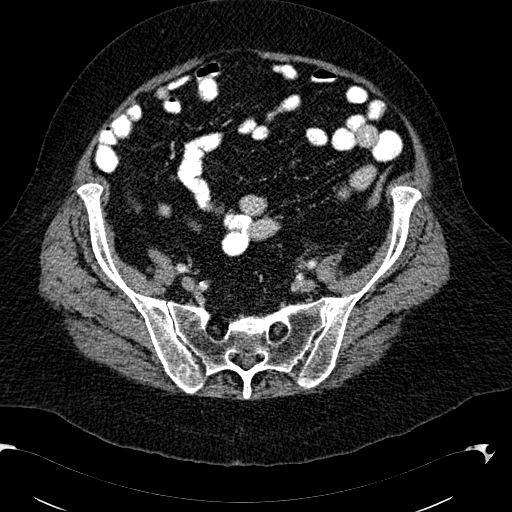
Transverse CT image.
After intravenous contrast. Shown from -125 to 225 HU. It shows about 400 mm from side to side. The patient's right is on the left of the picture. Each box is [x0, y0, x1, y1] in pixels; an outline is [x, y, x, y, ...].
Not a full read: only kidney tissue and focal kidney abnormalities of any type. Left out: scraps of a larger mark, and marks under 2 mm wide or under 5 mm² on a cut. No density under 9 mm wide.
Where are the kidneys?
This slice is roughly 8 cm below the level of the kidneys and shows no kidney.
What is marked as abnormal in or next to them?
None.